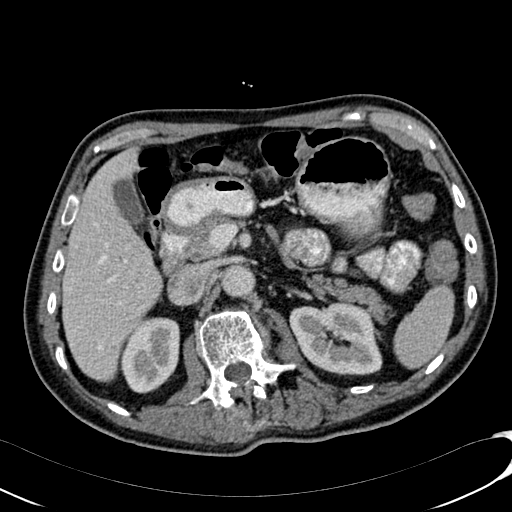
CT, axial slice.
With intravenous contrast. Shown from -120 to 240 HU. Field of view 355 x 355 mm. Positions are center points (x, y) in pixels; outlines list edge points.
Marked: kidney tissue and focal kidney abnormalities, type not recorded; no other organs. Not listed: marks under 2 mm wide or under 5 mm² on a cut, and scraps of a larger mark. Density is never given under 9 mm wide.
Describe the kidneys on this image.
Right kidney tissue: outline (162, 319) (170, 319) (175, 322) (180, 332) (178, 362) (176, 368) (175, 367) (173, 371) (156, 388) (147, 393) (136, 393) (137, 392) (135, 390) (131, 389) (133, 387) (130, 386) (128, 379) (123, 372) (122, 357) (124, 354) (126, 344) (130, 338) (146, 324) (152, 321), at the level of its upper pole. Left kidney tissue: outline (333, 304) (342, 304) (355, 307) (367, 313) (370, 317) (374, 337) (378, 346) (378, 352) (383, 360) (378, 370) (372, 373) (335, 372) (319, 367) (315, 363) (311, 362) (303, 353) (300, 342) (291, 327) (291, 315) (295, 310) (308, 307) (324, 313).
No focal abnormality is marked in either kidney on this image.